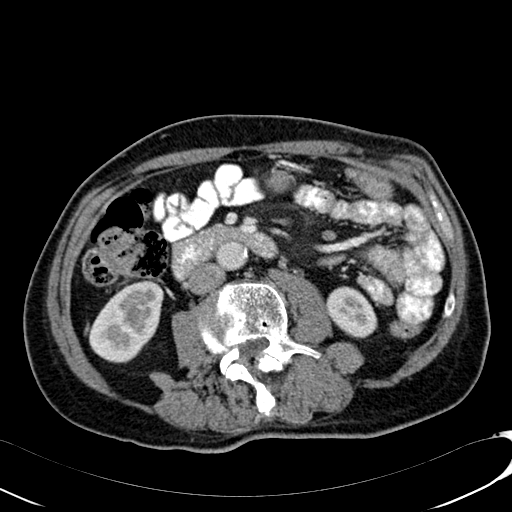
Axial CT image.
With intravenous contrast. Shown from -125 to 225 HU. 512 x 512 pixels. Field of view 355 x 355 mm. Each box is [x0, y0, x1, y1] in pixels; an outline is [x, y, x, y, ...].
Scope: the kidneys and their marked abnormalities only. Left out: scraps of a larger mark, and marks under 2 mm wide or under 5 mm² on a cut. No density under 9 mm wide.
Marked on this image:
Right kidney [88, 280, 165, 362]. The left renal parenchyma is at [326, 286, 378, 338], at the level of its lower pole.
No lesion is recorded in either kidney on this cut.